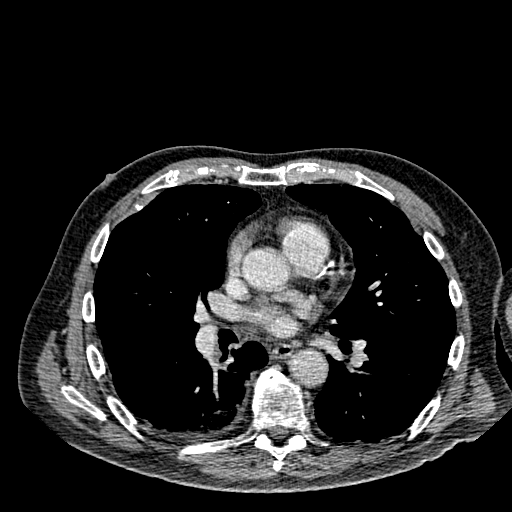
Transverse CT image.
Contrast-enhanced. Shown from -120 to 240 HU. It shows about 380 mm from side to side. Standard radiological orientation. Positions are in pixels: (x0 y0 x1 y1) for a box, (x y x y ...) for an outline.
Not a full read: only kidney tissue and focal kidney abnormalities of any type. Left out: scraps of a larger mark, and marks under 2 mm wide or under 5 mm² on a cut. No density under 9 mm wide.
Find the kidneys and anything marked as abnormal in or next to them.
No kidney is on this slice, which lies about 13 cm above the level of the kidney.